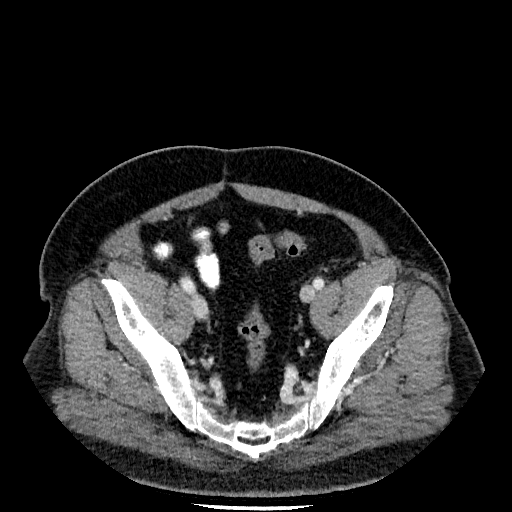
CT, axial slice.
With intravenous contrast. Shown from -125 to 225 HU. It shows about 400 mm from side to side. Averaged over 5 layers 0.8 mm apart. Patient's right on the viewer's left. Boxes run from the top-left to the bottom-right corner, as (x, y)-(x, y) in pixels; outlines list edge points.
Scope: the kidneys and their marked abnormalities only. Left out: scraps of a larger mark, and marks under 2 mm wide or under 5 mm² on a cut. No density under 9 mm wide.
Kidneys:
This slice is about 10 cm below the level of the kidney and shows no kidney.